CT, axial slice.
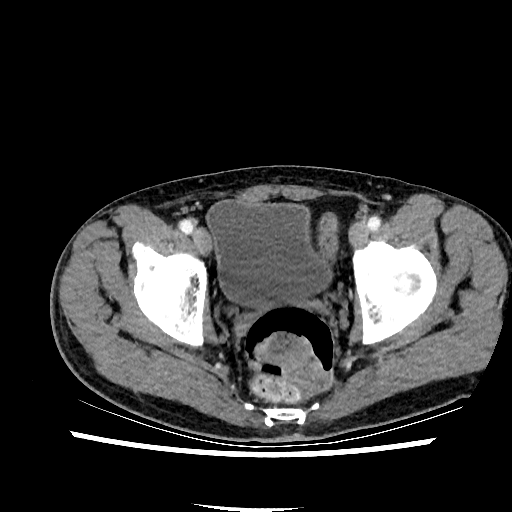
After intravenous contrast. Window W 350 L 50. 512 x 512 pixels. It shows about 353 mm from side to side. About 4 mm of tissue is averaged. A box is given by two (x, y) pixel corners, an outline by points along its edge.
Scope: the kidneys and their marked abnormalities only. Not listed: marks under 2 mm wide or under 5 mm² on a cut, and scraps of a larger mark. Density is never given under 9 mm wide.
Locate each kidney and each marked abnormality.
This slice is about 16 cm below the level of the kidneys and shows no kidney.